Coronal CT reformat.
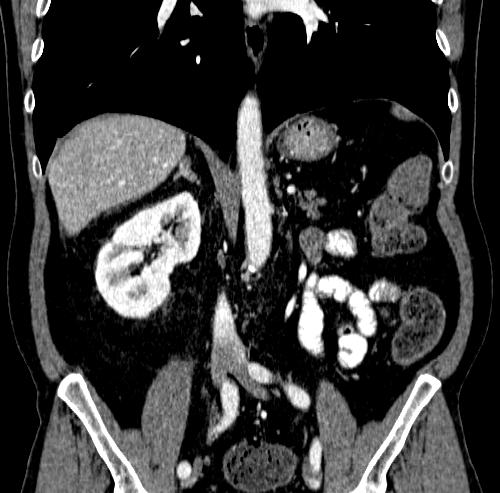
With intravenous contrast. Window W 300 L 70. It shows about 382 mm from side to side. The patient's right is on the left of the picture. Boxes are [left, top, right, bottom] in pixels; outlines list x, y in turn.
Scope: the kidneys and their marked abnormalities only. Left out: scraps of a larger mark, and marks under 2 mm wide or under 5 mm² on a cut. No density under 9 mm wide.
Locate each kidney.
Right kidney [93, 190, 204, 320]. The left renal fossa holds no kidney.
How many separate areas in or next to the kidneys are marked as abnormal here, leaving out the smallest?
None to list on this cut.